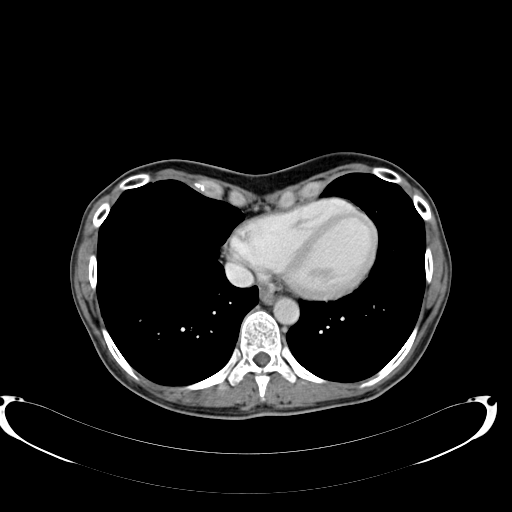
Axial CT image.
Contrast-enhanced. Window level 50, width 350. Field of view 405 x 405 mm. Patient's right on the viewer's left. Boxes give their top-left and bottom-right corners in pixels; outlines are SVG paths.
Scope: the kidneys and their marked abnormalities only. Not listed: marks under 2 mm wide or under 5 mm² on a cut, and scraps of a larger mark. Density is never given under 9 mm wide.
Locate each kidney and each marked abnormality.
The slice lies above the level of the kidney, by about 6 cm; no kidney tissue is cut.